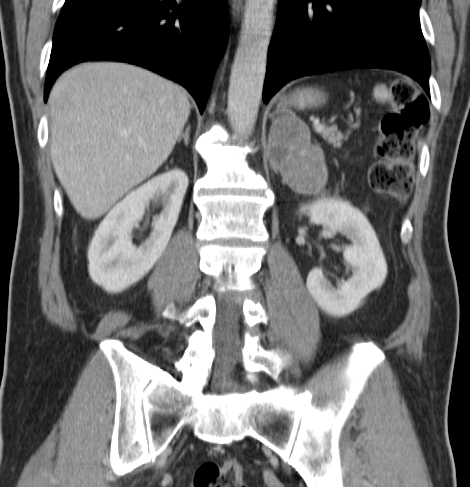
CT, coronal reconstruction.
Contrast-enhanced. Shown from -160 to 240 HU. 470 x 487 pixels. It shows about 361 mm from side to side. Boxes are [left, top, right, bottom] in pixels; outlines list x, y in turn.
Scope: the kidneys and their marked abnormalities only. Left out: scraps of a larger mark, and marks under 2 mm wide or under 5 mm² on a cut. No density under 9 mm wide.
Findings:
Right kidney tissue: [86, 166, 190, 295]. Left kidney tissue: [300, 197, 389, 319].
No focal abnormality is marked in either kidney on this image.